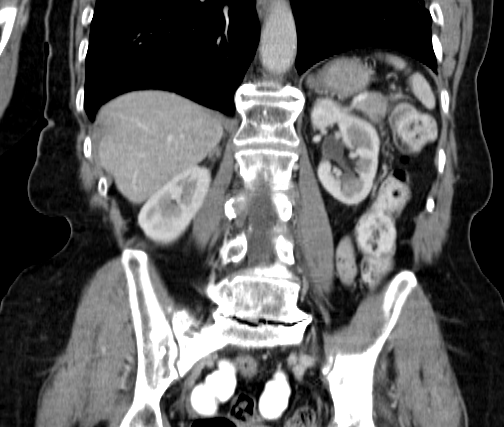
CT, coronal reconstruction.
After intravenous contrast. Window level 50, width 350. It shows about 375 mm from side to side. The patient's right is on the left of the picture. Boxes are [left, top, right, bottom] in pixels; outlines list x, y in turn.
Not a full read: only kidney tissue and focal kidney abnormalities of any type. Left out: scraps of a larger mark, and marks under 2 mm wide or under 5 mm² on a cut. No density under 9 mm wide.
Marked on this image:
Right kidney tissue: outline [192, 167, 204, 167, 209, 170, 210, 183, 207, 195, 200, 207, 193, 215, 178, 238, 167, 243, 150, 239, 139, 223, 141, 208, 156, 192, 169, 181, 174, 179, 186, 169, 190, 169]. Left kidney tissue: outline [319, 101, 335, 102, 341, 111, 352, 113, 359, 117, 371, 125, 376, 131, 378, 139, 378, 159, 376, 174, 368, 196, 357, 206, 347, 206, 335, 198, 321, 183, 318, 177, 318, 166, 322, 162, 327, 162, 331, 165, 332, 170, 335, 172, 337, 177, 356, 177, 358, 175, 356, 167, 359, 159, 359, 157, 355, 150, 343, 141, 343, 137, 340, 133, 337, 123, 336, 122, 331, 125, 328, 125, 323, 129, 316, 129, 312, 124, 314, 106].
No focal abnormality is marked in either kidney on this image.